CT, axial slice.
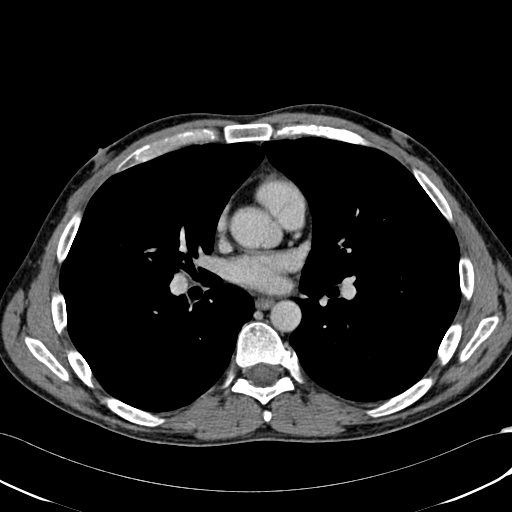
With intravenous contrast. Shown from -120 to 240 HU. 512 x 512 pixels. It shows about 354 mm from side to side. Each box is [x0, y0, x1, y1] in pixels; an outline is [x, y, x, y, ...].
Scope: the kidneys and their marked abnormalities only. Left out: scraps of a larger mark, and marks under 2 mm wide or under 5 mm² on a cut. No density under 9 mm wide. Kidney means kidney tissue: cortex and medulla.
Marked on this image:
No kidney is on this slice, which lies roughly 15 cm above the level of the kidneys.